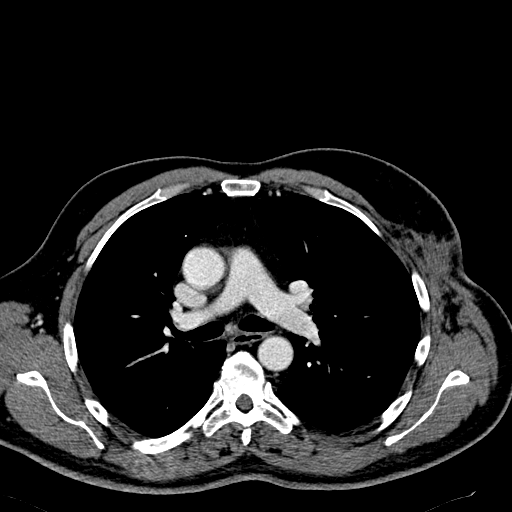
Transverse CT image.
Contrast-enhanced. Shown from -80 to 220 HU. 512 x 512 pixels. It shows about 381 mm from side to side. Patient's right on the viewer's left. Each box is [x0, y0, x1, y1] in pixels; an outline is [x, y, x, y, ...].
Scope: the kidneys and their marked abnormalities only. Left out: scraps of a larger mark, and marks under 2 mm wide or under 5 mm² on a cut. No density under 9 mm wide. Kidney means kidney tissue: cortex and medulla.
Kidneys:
The slice lies above the level of the kidneys, by about 16 cm; no kidney tissue is cut.